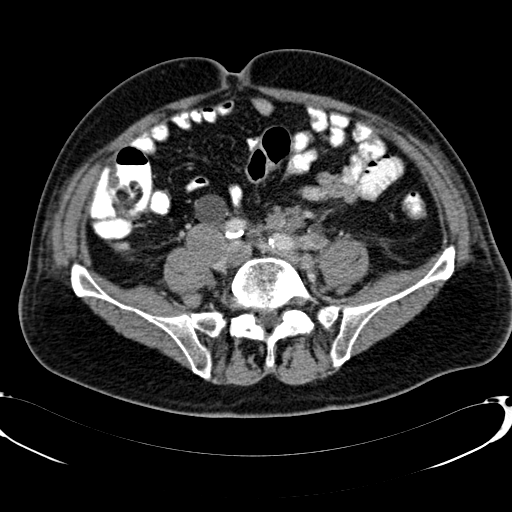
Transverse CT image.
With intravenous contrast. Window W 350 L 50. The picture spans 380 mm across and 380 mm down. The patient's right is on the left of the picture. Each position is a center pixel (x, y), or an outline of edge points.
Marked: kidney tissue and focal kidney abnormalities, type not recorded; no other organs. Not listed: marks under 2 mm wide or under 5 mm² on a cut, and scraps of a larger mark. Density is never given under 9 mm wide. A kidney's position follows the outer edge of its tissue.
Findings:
No kidney is on this slice, which lies about 5 cm below the level of the kidneys.